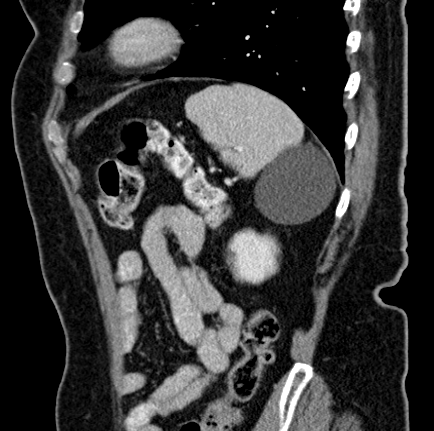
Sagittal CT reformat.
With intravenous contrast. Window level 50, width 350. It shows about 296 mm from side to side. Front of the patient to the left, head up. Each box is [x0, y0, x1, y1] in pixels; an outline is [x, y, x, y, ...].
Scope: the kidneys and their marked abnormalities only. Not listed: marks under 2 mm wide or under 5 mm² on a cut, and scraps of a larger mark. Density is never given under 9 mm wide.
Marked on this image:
The left renal parenchyma is at [227, 229, 280, 285].
58 x 50 mm abnormality of the left kidney, outline [302, 144, 309, 144, 317, 148, 332, 165, 337, 180, 335, 194, 333, 199, 325, 209, 318, 216, 307, 222, 294, 225, 286, 225, 274, 222, 262, 214, 254, 200, 254, 189, 257, 180, 266, 167, 279, 154, 289, 148]; on this cut it lies apart from the kidney tissue, which it reaches on other slices; average density 5 HU, near water density.